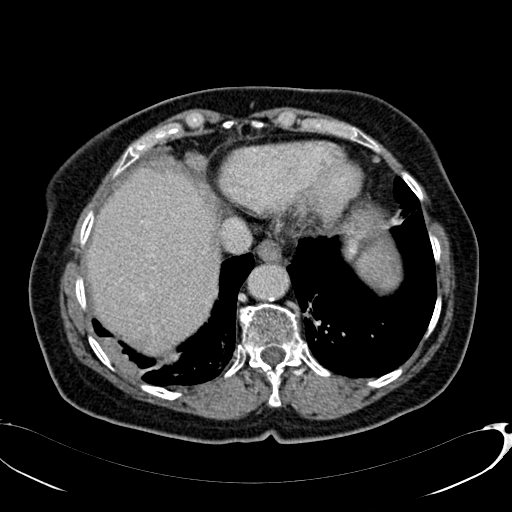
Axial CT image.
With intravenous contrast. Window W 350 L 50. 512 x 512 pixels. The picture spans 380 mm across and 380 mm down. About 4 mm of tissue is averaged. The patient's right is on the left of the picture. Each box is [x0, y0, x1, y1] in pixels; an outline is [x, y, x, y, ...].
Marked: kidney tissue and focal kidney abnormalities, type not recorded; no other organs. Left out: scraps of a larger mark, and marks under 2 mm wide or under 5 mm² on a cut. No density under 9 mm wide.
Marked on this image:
The slice lies above the level of the kidneys, by about 6 cm; no kidney tissue is cut.